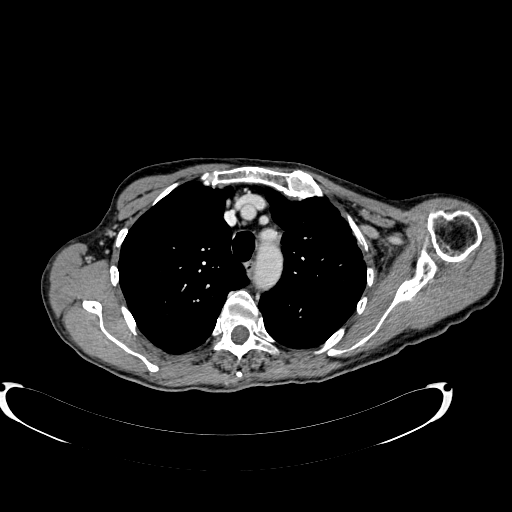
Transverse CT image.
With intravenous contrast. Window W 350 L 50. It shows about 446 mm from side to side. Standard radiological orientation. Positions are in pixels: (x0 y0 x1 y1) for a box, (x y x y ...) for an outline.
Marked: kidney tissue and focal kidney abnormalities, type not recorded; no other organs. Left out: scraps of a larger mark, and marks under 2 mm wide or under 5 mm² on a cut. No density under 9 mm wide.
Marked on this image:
No kidney is on this slice, which lies roughly 22 cm above the level of the kidneys.